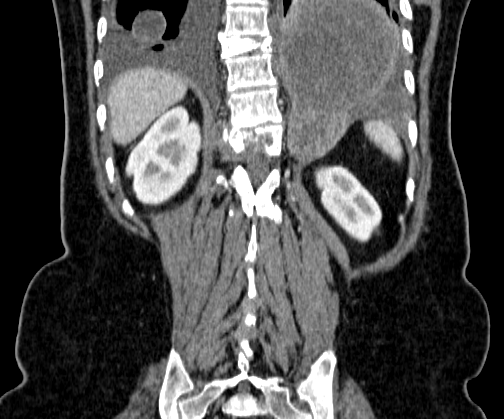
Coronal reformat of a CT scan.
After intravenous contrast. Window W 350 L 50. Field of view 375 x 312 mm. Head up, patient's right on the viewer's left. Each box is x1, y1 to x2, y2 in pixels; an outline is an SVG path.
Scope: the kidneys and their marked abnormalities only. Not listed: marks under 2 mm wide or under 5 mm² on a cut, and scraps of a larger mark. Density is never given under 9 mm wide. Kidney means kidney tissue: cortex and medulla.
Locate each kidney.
Right kidney tissue: outline M175 107H184L187 111L189 118L193 122L196 121L199 125V136L201 138L202 145L200 148L198 161L195 166L196 171L177 193L166 201L158 204H144L139 200L136 195L132 177L130 175H126L127 165L131 158L132 150L142 140L152 125L156 122L159 117Z. Left kidney tissue: outline M330 167H344L363 185L380 206V211L382 214L379 227L375 228L372 235L368 238H365L363 240H357L353 238L338 224L329 214V211L325 207L322 201V193L316 182L318 180V177L315 172L326 171Z.
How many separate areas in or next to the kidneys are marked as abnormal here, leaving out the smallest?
None.
No focal abnormality is marked in either kidney on this image.